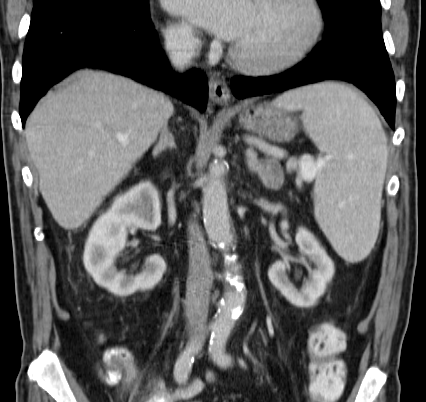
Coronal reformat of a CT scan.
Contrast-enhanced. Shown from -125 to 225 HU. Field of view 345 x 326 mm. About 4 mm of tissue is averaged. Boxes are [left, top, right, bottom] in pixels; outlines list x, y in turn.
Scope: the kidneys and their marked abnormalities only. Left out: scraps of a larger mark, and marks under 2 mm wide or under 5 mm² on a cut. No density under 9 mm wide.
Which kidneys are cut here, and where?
Right kidney tissue: outline [142, 181, 151, 181, 162, 195, 161, 221, 156, 231, 143, 231, 142, 226, 129, 226, 125, 229, 124, 230, 127, 236, 120, 247, 119, 254, 116, 258, 118, 261, 118, 267, 132, 274, 140, 272, 145, 265, 148, 254, 159, 254, 163, 259, 166, 268, 159, 283, 156, 284, 151, 290, 139, 291, 124, 296, 108, 291, 95, 284, 85, 268, 84, 252, 93, 225, 100, 218, 113, 200, 133, 185, 140, 183]. Left kidney tissue: outline [300, 227, 306, 228, 314, 235, 333, 261, 335, 267, 334, 276, 327, 286, 325, 293, 317, 304, 311, 309, 298, 309, 292, 305, 273, 286, 268, 276, 269, 268, 275, 261, 288, 260, 292, 261, 290, 263, 289, 278, 298, 288, 302, 286, 304, 281, 310, 278, 310, 273, 313, 268, 313, 266, 307, 260, 298, 259, 300, 252, 295, 241, 295, 235].
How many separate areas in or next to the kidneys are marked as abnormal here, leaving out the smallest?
None to list on this cut.
No focal abnormality is marked in the left kidney on this image.